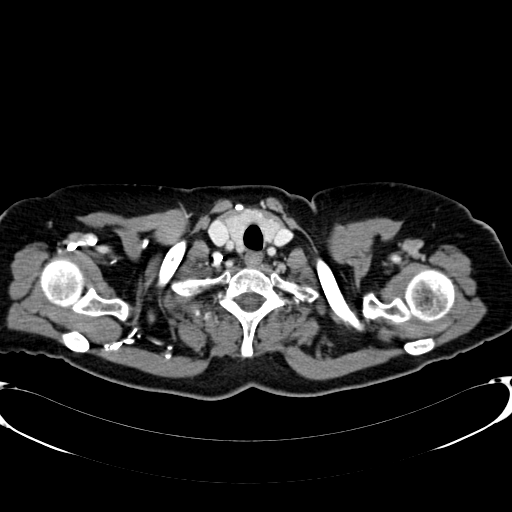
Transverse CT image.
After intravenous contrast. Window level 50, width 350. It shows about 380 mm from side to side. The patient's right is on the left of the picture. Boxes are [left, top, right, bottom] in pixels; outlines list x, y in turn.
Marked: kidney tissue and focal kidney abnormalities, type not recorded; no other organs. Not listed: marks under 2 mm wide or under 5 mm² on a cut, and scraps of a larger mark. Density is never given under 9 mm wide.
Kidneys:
This slice is roughly 27 cm above the level of the kidney and shows no kidney.